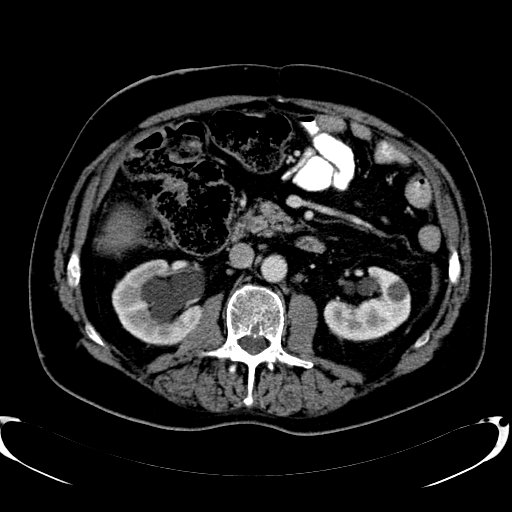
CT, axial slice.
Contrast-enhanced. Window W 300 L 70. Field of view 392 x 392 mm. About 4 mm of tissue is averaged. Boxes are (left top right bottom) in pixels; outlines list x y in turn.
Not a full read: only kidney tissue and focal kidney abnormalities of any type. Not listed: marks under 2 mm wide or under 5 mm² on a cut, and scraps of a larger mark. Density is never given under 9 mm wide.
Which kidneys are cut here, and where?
Right kidney (110 258 203 347), cut through its middle third. Left kidney tissue: outline (370 266 377 266 378 268 388 270 389 272 396 274 398 277 401 278 392 283 387 288 386 293 392 300 397 302 402 301 407 293 410 293 411 301 408 319 404 323 399 325 396 329 394 329 392 332 385 334 381 337 372 338 371 340 349 340 348 338 342 338 337 336 335 333 332 332 327 322 325 321 325 306 330 300 340 300 341 302 347 304 348 306 357 308 360 304 367 302 368 300 379 299 381 297 381 290 379 284 372 280 370 275 368 274 368 268); the slice crosses its middle third.
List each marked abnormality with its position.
17 x 17 mm lesion of the left kidney, anterolateral part, at (385 278 410 303); mean about 30 HU, lower than the kidney tissue beside it (about 140 HU).